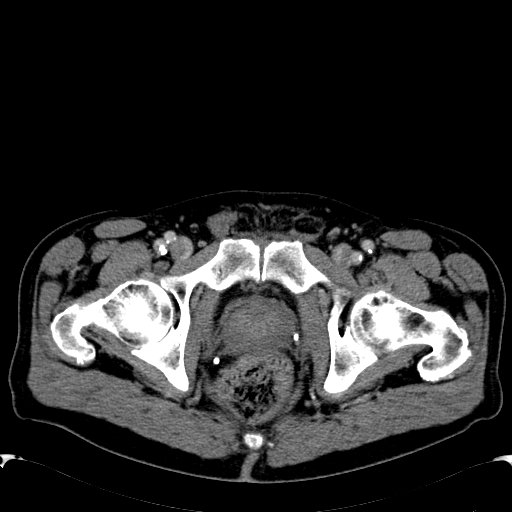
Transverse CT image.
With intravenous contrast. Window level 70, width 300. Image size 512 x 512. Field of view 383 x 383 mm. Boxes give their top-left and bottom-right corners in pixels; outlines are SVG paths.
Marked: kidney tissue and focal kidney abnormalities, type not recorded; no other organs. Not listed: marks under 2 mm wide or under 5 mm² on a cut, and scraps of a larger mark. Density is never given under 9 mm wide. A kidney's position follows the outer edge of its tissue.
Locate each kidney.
The slice lies below the level of the kidneys, by about 19 cm; no kidney tissue is cut.
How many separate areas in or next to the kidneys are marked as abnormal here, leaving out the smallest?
None.